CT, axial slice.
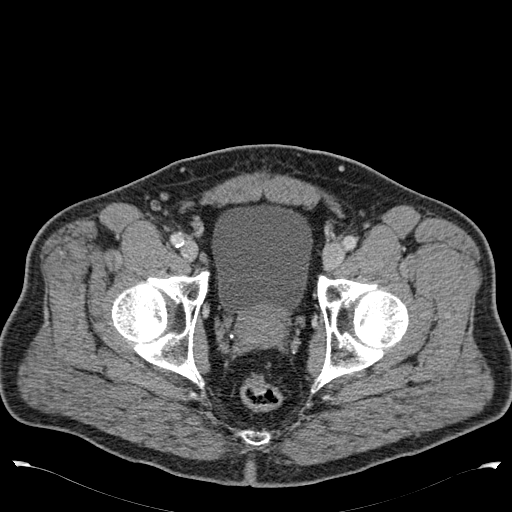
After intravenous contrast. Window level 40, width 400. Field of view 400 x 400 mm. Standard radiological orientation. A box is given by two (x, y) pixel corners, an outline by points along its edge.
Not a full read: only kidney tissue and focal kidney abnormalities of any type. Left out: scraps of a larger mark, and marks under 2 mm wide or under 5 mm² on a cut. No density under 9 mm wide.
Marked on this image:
The slice lies below the level of the kidneys, by about 17 cm; no kidney tissue is cut.